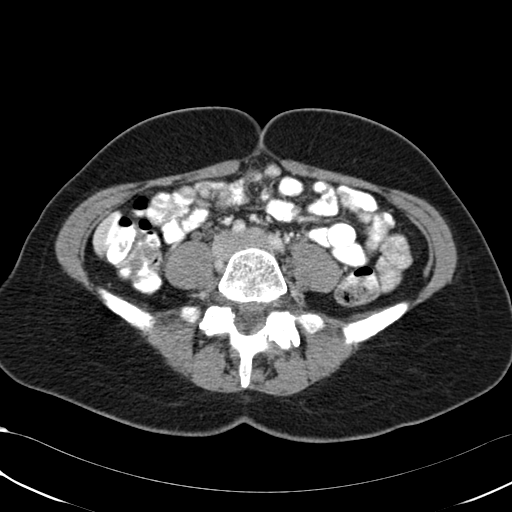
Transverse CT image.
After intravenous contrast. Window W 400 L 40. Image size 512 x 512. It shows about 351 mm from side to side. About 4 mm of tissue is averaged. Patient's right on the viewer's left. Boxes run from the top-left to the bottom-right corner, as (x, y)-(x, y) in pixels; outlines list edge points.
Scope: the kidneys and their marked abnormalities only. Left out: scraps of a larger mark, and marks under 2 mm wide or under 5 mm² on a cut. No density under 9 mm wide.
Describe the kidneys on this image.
No kidney is on this slice, which lies about 4 cm below the level of the kidneys.